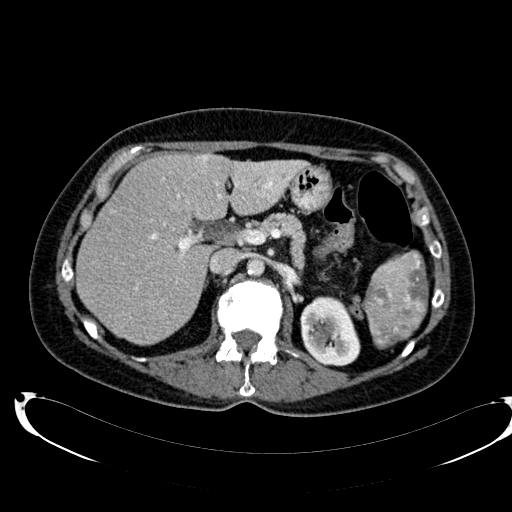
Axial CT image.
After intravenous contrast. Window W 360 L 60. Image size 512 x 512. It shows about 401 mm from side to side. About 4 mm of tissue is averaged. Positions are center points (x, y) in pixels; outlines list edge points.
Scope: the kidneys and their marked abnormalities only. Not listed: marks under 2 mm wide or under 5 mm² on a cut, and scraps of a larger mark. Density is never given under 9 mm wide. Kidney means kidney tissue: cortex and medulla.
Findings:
No right kidney on this image. Left kidney tissue: outline (322, 299) (338, 301) (344, 306) (353, 326) (355, 334) (357, 336) (357, 341) (359, 344) (358, 355) (352, 362) (343, 366) (326, 365) (322, 362) (318, 362) (320, 360) (315, 356) (309, 353) (303, 342) (302, 317) (304, 310) (312, 302).
The left kidney shows no marked abnormality here.